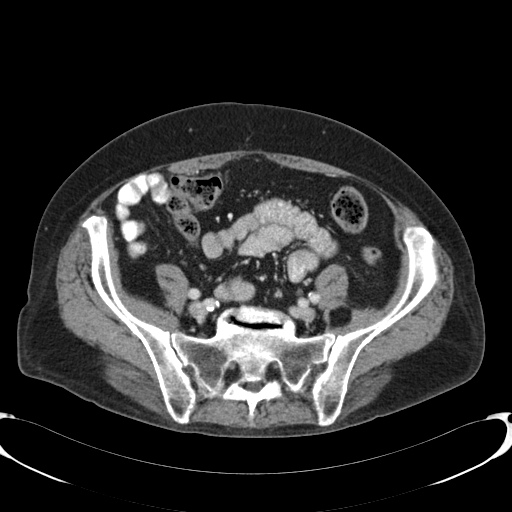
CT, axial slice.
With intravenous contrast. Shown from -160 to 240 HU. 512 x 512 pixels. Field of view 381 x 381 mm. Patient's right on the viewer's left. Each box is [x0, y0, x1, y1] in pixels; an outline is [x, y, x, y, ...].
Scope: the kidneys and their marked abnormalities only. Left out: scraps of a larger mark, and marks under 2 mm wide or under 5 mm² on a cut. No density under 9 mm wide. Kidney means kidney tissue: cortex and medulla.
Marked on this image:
The slice lies below the level of the kidney, by roughly 4 cm; no kidney tissue is cut.